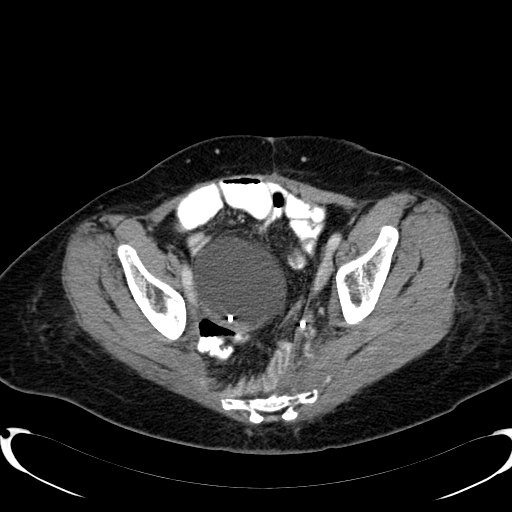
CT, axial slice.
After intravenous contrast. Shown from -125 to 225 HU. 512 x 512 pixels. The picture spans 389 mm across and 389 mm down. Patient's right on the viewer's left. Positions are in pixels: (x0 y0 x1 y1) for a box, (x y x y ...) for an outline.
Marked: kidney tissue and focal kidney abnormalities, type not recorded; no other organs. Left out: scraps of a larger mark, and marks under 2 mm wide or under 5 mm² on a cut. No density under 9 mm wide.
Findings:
No kidney is on this slice, which lies about 14 cm below the level of the kidneys.